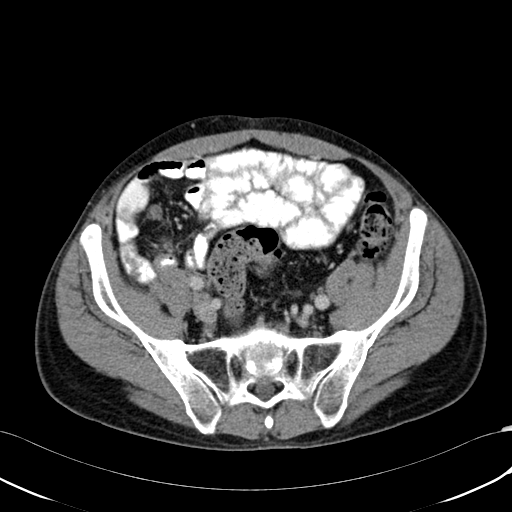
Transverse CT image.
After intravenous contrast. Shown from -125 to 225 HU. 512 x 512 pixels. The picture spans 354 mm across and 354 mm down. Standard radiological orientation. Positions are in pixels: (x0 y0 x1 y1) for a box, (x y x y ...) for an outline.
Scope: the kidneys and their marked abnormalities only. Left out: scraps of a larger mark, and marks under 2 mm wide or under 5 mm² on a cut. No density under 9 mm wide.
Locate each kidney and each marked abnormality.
This slice is about 8 cm below the level of the kidneys and shows no kidney.